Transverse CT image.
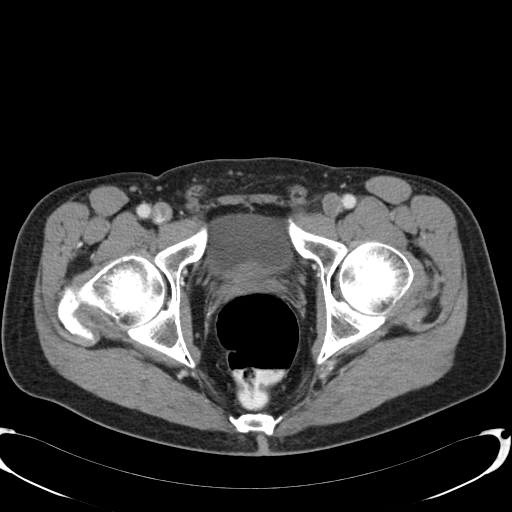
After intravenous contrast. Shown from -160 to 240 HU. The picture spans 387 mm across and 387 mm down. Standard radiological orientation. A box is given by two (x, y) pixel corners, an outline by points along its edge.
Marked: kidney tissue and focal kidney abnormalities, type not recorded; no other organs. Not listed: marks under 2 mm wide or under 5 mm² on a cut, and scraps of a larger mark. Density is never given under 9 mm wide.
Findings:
No kidney is on this slice, which lies about 22 cm below the level of the kidney.